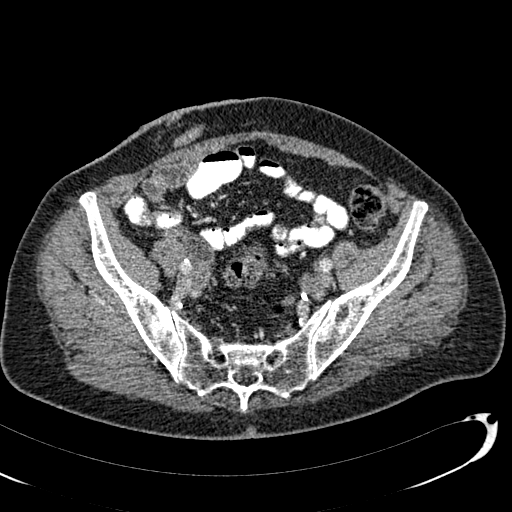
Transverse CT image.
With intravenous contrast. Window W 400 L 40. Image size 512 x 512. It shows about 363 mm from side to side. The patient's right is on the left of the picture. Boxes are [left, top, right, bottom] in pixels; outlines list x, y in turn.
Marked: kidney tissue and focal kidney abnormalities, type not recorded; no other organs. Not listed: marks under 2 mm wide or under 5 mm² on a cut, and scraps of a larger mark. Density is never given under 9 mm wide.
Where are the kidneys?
No kidney is on this slice, which lies about 7 cm below the level of the kidneys.
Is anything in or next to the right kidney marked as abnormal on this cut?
No.
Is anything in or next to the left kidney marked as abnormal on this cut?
No.